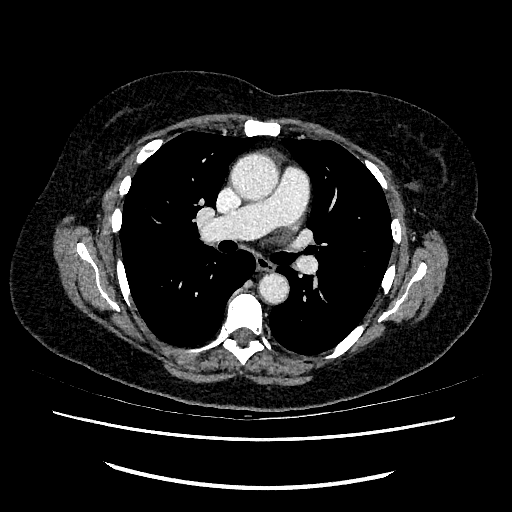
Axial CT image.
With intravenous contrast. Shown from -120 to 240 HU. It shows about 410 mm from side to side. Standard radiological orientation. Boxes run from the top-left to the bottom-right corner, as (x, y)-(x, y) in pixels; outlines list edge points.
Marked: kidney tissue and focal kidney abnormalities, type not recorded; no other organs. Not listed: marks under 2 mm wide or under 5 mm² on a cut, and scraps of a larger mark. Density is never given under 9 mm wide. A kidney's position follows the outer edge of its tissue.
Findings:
No kidney is on this slice, which lies about 13 cm above the level of the kidneys.